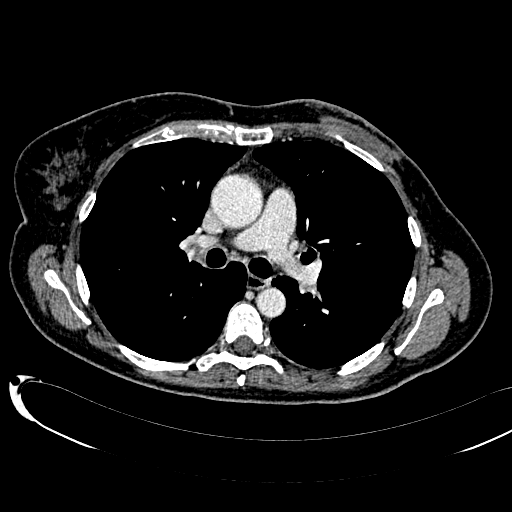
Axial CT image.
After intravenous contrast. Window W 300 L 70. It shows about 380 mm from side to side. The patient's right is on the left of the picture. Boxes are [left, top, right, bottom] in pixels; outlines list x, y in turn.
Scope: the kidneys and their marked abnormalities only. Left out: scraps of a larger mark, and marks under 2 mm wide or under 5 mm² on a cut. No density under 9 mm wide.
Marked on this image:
The slice lies above the level of the kidneys, by roughly 15 cm; no kidney tissue is cut.